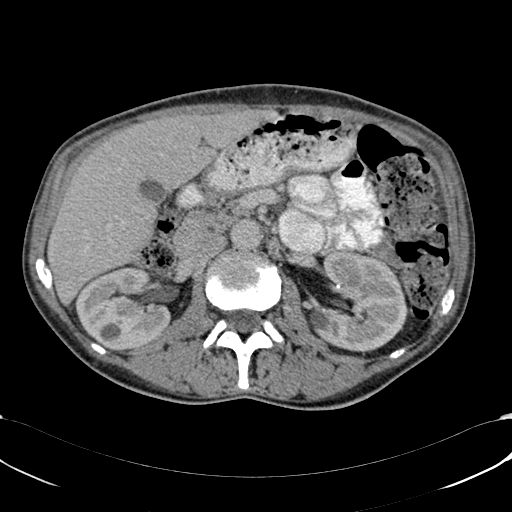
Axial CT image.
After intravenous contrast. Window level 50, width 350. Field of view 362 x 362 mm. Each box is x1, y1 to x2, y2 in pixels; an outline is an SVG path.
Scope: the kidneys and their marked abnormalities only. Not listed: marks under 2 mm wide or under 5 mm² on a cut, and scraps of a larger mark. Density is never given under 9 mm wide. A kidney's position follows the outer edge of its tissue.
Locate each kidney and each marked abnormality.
Right kidney tissue: outline M124 268H135L139 270H144L142 272L147 275V282L141 287V290L139 292L122 293L116 291L110 295L113 297H123L126 299L139 301L144 305V309L148 313L155 307L164 306L170 313V321L166 330L155 340L147 344L128 349H112L97 341L85 330L76 310V301L82 291L89 284L99 278L109 275L118 270H122Z, at the level of its mid portion. Left kidney tissue: outline M341 251L353 252L380 261L394 274L402 290L404 303L406 307L405 322L396 336L384 346L376 348L373 351H353L346 348L337 347L319 338L314 331L319 327L323 330L325 328L328 321L322 313L323 312L334 314L343 313L355 320H359L363 317V311L360 313H354L351 309L359 293L353 289L346 288L336 283L328 278L326 275L324 260L328 255Z, at the level of its mid portion.
[{"finding": "focal lesion", "kidney": "right", "site": "posterior part", "size": "14 x 11 mm", "density": "average density 15 HU, near water density, lower than the kidney tissue beside it (about 115 HU)", "location": "x1=100 y1=323 x2=121 y2=341"},
{"finding": "focal lesion", "kidney": "left", "site": "medial part", "size": "16 x 11 mm", "density": "about 15 HU inside, close to water in density", "location": "x1=310 y1=308 x2=329 y2=331"}]